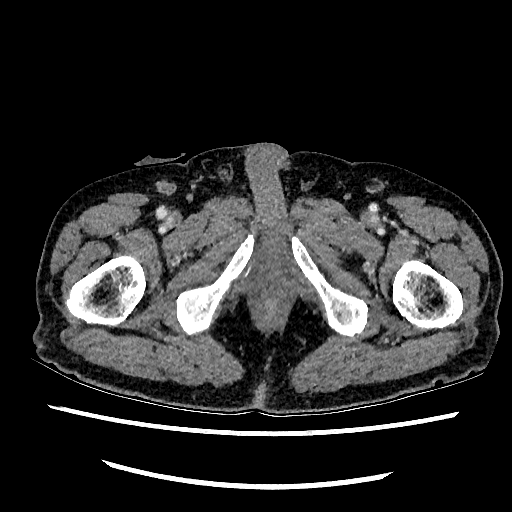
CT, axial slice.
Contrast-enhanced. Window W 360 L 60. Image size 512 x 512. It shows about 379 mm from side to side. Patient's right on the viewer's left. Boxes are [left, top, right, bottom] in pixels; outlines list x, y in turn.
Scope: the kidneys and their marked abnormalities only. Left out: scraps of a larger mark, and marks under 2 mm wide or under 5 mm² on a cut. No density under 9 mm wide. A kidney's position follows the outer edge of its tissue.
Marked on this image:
No kidney is on this slice, which lies about 23 cm below the level of the kidneys.